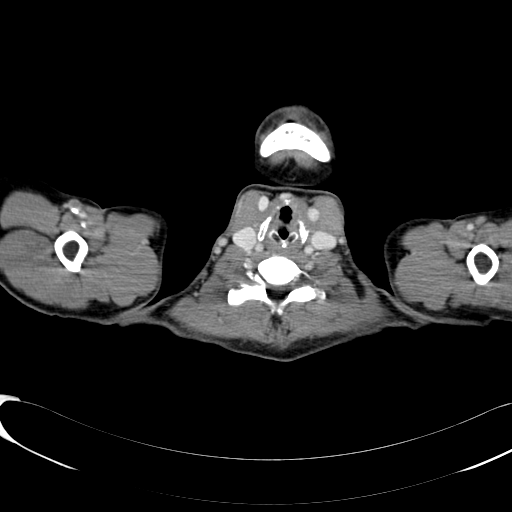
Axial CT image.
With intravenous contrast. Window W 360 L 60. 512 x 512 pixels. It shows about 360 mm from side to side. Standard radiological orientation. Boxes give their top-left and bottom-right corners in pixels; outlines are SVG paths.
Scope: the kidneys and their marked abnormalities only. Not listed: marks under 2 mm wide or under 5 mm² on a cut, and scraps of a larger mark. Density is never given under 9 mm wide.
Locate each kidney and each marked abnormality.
No kidney is on this slice, which lies roughly 27 cm above the level of the kidneys.